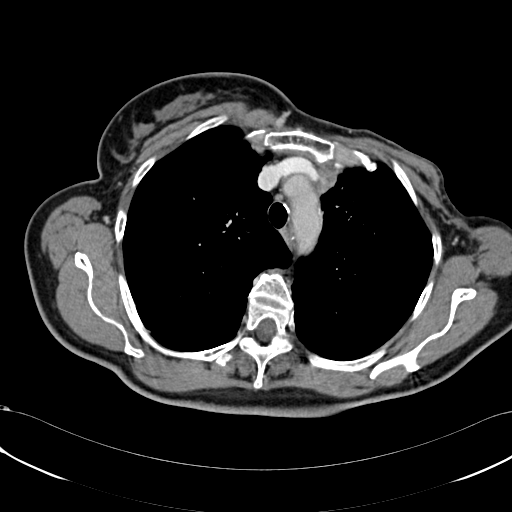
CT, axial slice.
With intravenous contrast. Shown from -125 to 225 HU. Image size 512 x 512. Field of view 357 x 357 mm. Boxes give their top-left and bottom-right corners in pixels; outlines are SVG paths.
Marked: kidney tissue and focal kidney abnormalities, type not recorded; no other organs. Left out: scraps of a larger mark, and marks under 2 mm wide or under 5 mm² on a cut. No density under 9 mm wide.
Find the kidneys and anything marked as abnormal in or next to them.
This slice is about 22 cm above the level of the kidneys and shows no kidney.